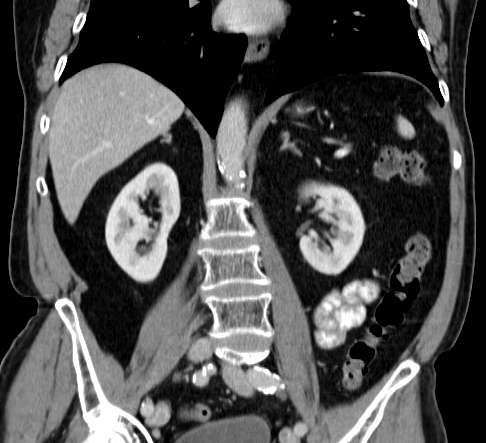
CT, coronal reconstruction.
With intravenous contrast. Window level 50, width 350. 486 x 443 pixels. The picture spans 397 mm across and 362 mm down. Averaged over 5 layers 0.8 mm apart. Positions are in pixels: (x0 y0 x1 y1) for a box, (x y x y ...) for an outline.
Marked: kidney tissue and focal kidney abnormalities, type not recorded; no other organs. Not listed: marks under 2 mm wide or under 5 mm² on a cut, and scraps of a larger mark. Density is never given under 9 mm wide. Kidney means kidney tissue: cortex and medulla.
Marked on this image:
The right renal parenchyma is at (103 160 183 285). Left kidney (298 182 367 278).
No focal abnormality is marked in the left kidney on this image.